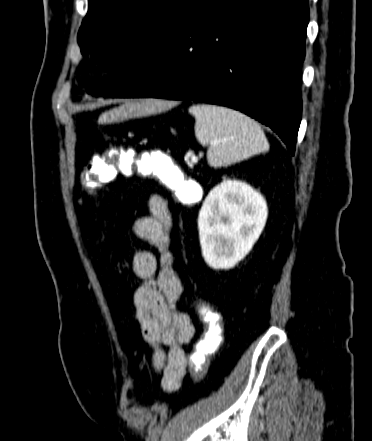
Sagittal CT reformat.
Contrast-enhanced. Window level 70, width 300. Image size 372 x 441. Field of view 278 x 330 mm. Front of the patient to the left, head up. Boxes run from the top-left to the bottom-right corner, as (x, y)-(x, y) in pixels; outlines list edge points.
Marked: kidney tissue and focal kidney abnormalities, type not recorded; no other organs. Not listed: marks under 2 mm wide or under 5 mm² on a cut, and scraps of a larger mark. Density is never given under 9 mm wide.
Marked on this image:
The left renal parenchyma is at (196, 176)-(270, 273).
No focal abnormality is marked in the left kidney on this image.